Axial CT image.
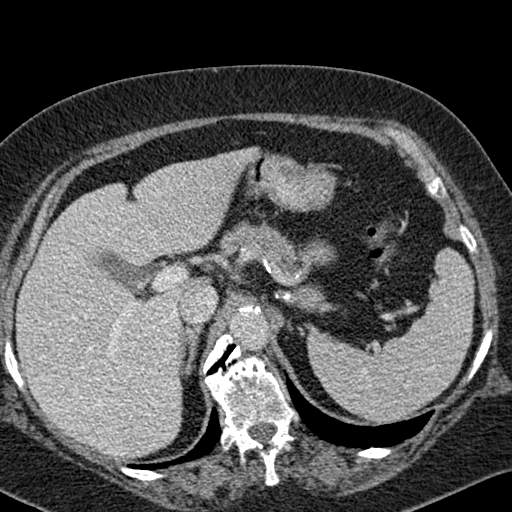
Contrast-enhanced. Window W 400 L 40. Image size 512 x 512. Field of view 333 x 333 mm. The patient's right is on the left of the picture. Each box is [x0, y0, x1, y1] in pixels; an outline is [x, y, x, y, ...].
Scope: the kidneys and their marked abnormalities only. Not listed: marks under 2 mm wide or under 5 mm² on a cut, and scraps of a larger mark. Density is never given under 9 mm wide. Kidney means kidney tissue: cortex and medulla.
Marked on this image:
The slice lies above the level of the kidneys, by less than 3 cm; no kidney tissue is cut.